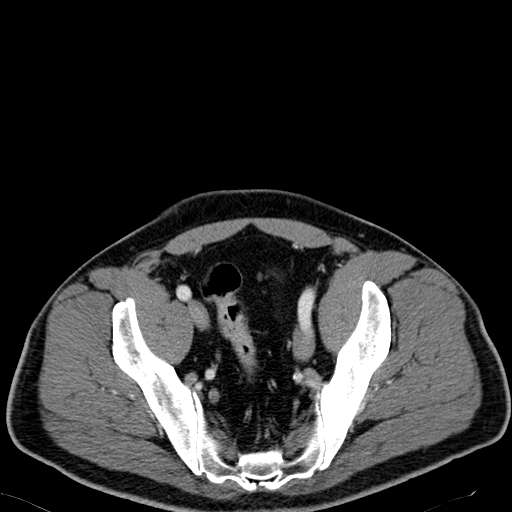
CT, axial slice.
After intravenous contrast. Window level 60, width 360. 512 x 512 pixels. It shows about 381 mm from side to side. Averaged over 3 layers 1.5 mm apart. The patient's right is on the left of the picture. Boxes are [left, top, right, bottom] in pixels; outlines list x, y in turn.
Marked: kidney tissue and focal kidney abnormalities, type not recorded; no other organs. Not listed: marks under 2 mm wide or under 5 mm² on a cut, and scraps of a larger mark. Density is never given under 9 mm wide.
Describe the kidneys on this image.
No kidney is on this slice, which lies roughly 14 cm below the level of the kidneys.